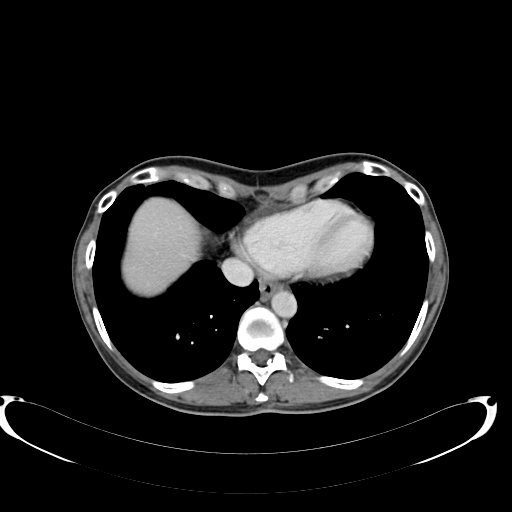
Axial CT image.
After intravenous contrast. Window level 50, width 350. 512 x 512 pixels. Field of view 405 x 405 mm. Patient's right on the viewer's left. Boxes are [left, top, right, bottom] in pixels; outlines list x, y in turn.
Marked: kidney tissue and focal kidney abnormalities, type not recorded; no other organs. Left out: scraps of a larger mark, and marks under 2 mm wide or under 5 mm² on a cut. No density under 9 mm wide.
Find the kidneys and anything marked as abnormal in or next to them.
The slice lies above the level of the kidney, by about 5 cm; no kidney tissue is cut.